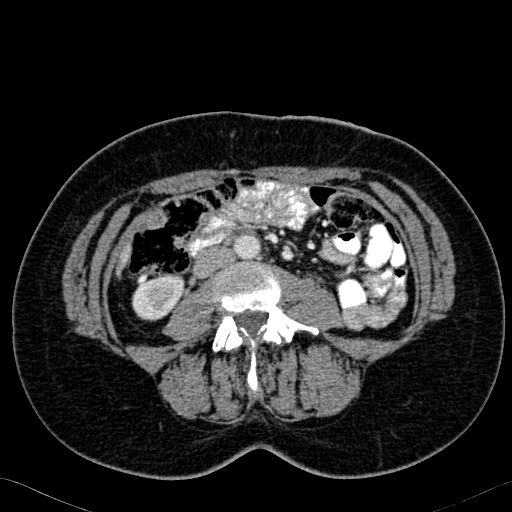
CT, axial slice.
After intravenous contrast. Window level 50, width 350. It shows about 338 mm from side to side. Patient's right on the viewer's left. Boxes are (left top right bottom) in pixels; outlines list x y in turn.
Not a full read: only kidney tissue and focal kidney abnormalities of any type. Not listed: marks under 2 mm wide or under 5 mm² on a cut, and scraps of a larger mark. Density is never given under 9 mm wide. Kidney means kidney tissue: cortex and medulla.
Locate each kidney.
Right kidney tissue: (130 272 186 323), cut through its lower third. No left kidney on this image.
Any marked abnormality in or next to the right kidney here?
No. The right kidney shows no marked focal lesion here.
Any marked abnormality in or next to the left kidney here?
No.